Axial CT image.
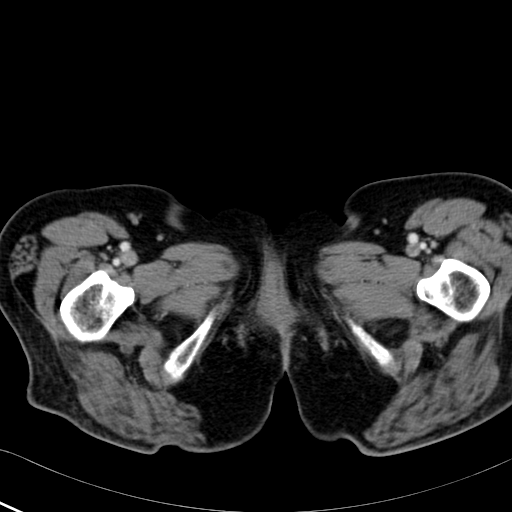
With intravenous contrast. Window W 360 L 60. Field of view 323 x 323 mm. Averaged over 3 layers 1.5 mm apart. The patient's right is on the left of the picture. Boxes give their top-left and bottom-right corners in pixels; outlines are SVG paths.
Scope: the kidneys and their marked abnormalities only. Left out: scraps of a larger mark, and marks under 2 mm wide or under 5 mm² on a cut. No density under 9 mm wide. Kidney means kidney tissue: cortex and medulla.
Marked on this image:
This slice is about 21 cm below the level of the kidneys and shows no kidney.